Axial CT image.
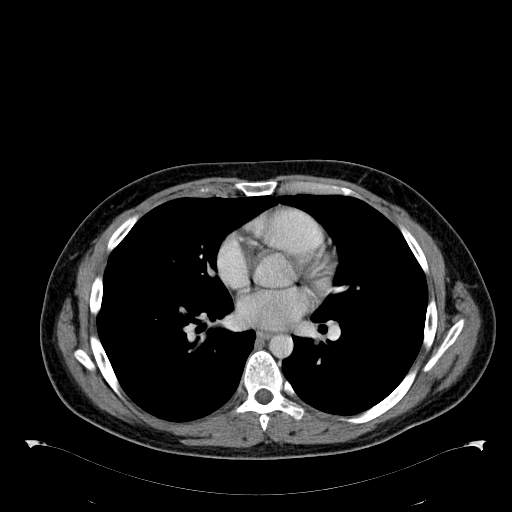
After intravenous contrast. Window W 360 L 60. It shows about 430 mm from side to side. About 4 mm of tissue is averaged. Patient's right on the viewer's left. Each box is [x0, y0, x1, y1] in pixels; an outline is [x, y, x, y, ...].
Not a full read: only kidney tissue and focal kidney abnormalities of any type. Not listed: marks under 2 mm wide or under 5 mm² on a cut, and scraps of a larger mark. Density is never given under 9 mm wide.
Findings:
No kidney is on this slice, which lies roughly 13 cm above the level of the kidneys.